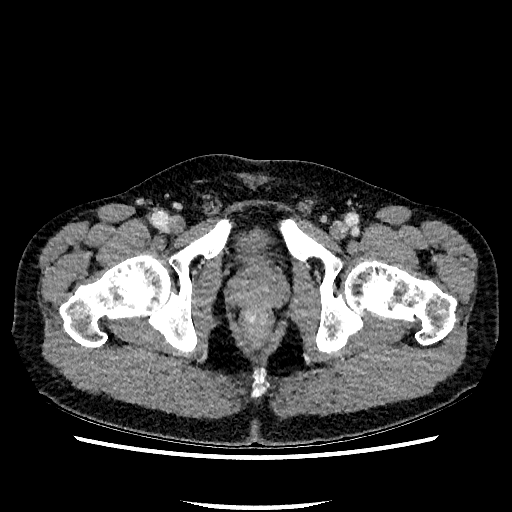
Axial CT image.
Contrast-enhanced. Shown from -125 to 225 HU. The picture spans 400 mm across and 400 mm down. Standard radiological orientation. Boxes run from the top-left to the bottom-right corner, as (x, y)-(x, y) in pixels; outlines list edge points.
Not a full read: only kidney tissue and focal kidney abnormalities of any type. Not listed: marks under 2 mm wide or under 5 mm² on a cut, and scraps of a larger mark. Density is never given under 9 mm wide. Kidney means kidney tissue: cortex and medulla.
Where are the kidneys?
No kidney is on this slice, which lies about 21 cm below the level of the kidneys.
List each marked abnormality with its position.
None.